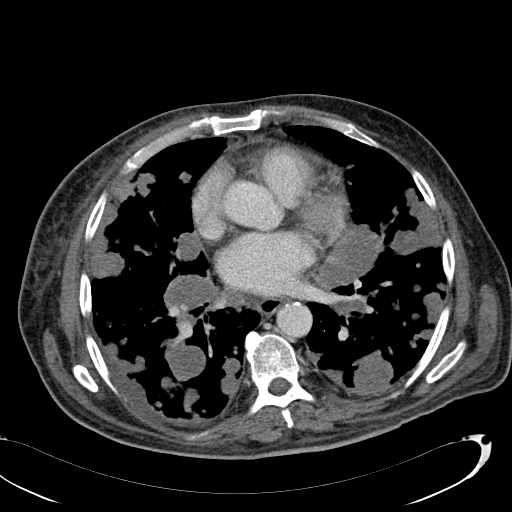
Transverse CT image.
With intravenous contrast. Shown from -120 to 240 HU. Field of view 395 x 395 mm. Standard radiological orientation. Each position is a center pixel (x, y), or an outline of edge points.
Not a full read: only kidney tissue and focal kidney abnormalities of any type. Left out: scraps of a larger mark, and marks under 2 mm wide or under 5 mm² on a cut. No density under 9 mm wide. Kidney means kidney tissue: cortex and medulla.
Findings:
The slice lies above the level of the kidneys, by about 10 cm; no kidney tissue is cut.